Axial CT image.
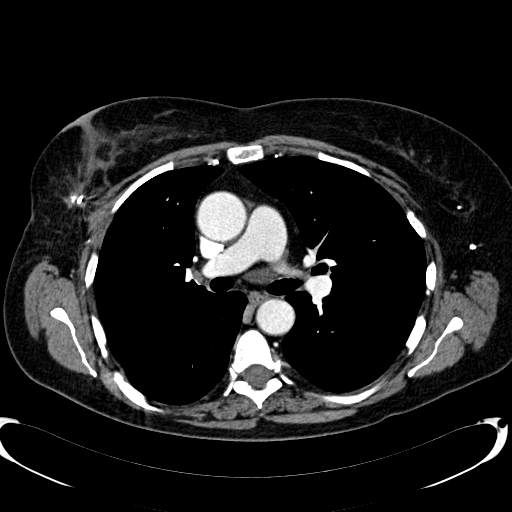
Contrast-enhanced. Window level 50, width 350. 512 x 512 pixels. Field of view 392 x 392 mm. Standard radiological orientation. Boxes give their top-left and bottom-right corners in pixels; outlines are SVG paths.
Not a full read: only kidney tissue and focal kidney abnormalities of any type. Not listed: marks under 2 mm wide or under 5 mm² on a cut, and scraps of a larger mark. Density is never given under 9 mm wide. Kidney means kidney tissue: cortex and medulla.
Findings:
This slice is about 18 cm above the level of the kidneys and shows no kidney.